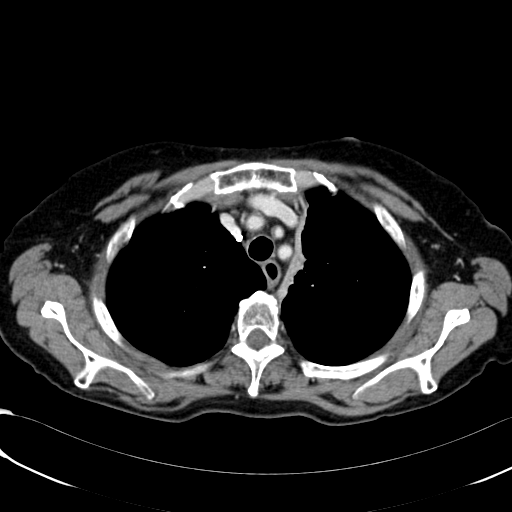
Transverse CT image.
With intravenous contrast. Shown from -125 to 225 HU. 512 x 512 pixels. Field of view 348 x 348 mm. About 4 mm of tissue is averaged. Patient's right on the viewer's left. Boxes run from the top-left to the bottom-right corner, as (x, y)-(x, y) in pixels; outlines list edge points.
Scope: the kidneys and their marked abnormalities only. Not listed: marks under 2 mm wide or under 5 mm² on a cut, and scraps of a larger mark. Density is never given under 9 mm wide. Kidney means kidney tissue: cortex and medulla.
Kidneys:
This slice is roughly 22 cm above the level of the kidneys and shows no kidney.